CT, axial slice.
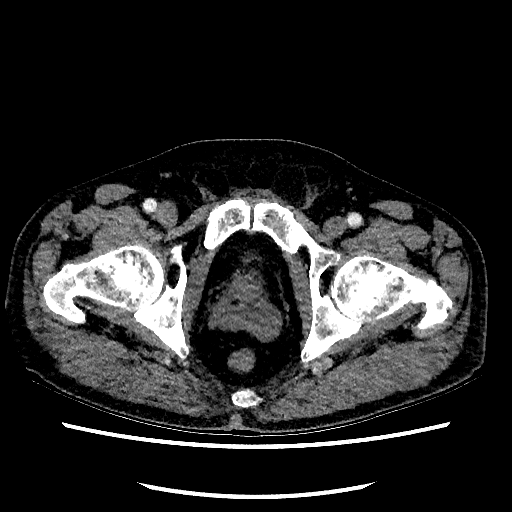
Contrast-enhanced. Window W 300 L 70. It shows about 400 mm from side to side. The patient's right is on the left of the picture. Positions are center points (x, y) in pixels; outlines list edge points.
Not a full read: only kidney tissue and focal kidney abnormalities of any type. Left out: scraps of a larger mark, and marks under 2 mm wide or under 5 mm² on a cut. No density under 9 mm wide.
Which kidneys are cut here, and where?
This slice is about 19 cm below the level of the kidneys and shows no kidney.
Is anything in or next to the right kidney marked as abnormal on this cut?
No.
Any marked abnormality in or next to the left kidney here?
No.